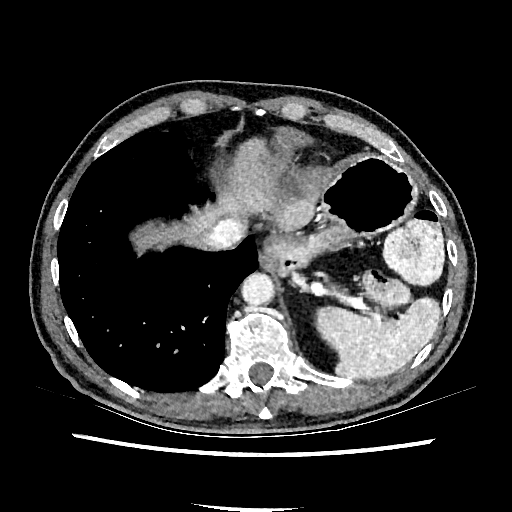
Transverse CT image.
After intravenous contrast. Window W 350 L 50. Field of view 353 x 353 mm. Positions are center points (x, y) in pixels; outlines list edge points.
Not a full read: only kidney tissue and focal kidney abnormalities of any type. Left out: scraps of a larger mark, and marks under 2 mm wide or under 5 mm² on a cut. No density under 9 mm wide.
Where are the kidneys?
This slice is less than 3 cm above the level of the kidneys and shows no kidney.
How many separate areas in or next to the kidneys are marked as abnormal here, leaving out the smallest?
None.